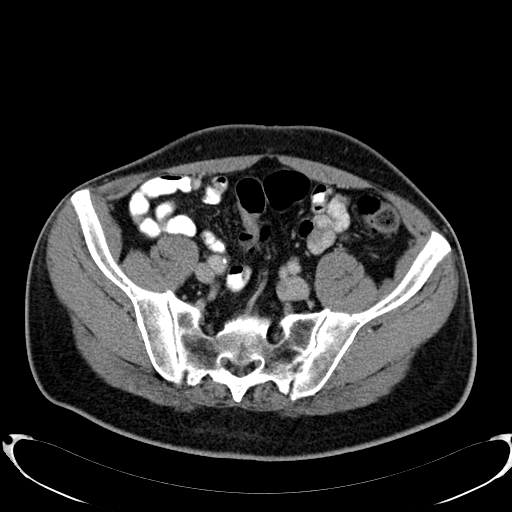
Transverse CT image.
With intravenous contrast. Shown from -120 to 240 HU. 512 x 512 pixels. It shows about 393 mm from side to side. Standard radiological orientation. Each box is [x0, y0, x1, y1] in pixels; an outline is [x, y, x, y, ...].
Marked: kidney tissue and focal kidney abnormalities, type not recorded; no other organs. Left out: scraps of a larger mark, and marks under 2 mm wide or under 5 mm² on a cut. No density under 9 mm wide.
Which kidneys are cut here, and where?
This slice is about 8 cm below the level of the kidneys and shows no kidney.
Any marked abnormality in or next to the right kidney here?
No.
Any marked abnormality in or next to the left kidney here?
No.